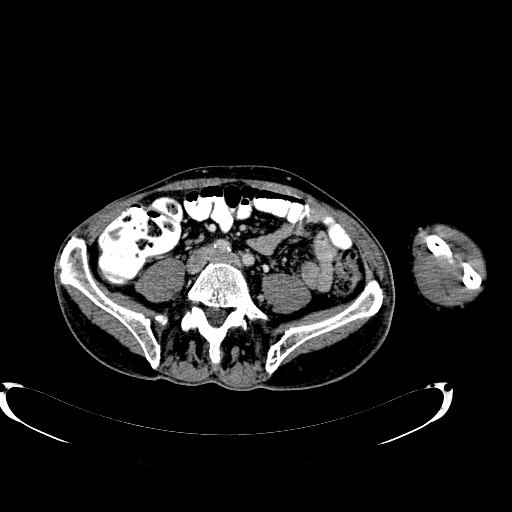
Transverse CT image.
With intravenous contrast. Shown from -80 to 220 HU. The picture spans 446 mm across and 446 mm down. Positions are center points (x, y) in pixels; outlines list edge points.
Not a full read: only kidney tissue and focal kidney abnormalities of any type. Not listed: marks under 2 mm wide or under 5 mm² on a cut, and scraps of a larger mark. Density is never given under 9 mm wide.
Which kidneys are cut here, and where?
The slice lies below the level of the kidneys, by roughly 4 cm; no kidney tissue is cut.
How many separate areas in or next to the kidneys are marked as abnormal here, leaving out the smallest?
None.